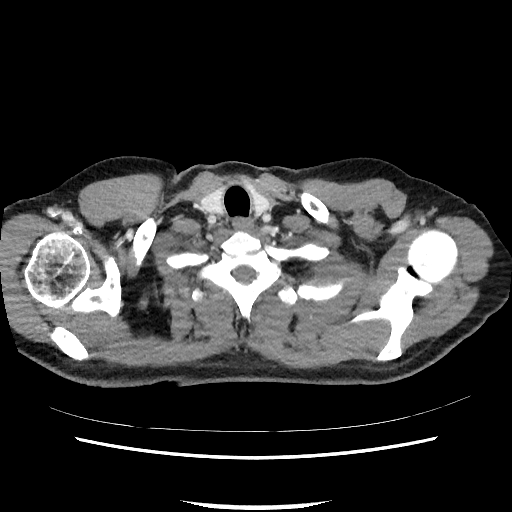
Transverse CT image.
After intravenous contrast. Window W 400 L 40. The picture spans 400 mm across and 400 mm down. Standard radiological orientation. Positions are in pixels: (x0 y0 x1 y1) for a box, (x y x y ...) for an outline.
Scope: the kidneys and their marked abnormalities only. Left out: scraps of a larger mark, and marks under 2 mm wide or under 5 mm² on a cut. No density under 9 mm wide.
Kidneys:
No kidney is on this slice, which lies roughly 27 cm above the level of the kidneys.